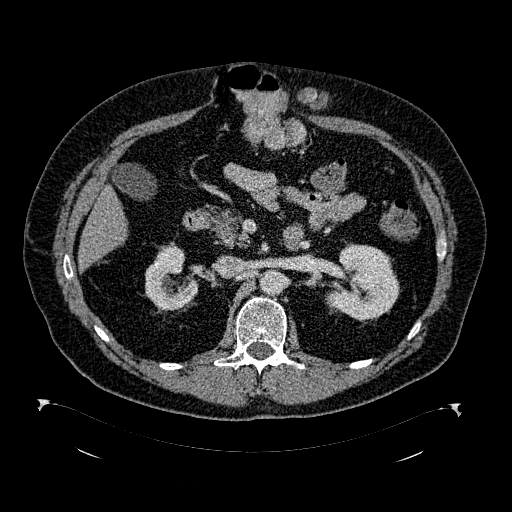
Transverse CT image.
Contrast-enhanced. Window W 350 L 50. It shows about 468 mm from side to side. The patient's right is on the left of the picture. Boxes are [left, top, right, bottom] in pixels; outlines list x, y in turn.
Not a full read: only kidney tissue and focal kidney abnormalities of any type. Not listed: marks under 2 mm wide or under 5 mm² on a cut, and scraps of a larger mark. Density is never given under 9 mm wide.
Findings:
Right kidney tissue: outline [166, 247, 180, 248, 184, 256, 184, 264, 183, 270, 181, 272, 168, 273, 162, 277, 161, 285, 164, 291, 167, 293, 173, 293, 184, 288, 191, 281, 195, 281, 197, 283, 197, 292, 194, 298, 186, 306, 177, 310, 165, 310, 154, 305, 148, 297, 145, 288, 146, 271, 148, 267, 156, 259, 157, 254]. Left kidney tissue: outline [355, 245, 370, 246, 386, 254, 390, 259, 395, 276, 399, 284, 399, 294, 392, 308, 388, 312, 377, 318, 365, 321, 355, 319, 338, 312, 331, 306, 328, 300, 329, 294, 332, 292, 353, 293, 356, 291, 355, 273, 352, 270, 347, 270, 340, 261, 341, 252, 345, 248], at the level of its mid portion.
No focal abnormality is marked in either kidney on this image.